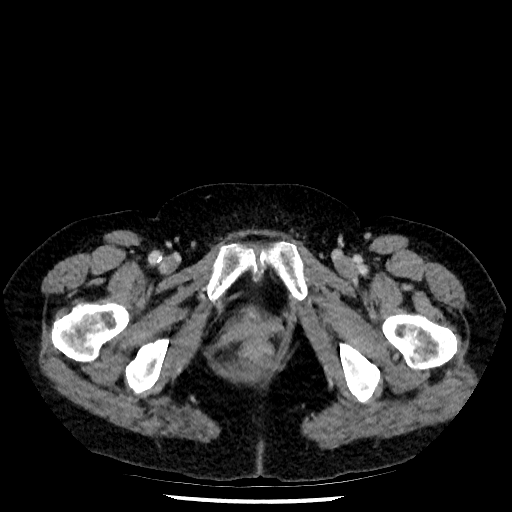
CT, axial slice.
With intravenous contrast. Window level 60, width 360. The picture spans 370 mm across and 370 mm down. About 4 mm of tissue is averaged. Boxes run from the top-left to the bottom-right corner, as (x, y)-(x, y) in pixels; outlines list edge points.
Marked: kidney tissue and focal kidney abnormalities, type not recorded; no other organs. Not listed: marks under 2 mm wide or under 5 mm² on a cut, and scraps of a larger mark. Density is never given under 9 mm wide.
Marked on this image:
The slice lies below the level of the kidneys, by about 17 cm; no kidney tissue is cut.